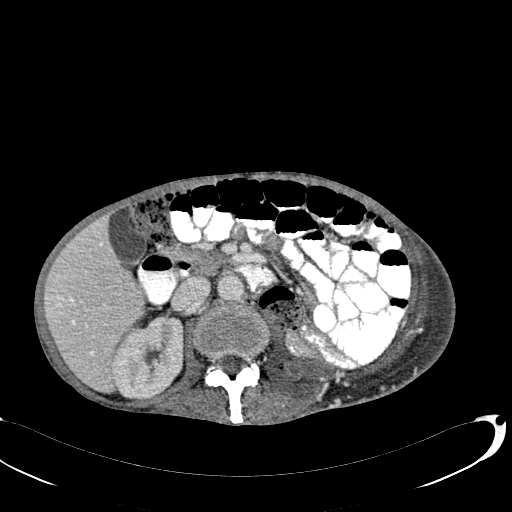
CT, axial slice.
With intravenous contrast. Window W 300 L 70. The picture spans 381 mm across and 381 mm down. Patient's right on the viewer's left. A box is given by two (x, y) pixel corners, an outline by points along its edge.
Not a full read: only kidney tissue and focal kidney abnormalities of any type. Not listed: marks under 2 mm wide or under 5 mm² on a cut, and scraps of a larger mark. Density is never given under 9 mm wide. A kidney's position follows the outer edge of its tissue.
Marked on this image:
Right kidney tissue: (111, 316)-(185, 401), at the level of its upper pole. The left renal fossa holds no kidney.
No focal abnormality is recorded in the right kidney on this cut.